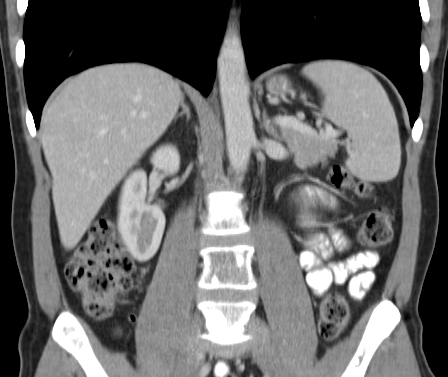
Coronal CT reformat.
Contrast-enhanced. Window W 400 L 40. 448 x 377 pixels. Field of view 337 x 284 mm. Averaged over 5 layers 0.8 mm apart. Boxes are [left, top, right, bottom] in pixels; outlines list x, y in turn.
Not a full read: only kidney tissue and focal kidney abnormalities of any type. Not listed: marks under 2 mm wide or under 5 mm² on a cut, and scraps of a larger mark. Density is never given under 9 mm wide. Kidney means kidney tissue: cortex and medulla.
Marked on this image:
Right kidney tissue: in two parts, outline [137, 170, 143, 170, 147, 176, 147, 190, 145, 200, 153, 205, 157, 204, 165, 217, 165, 229, 159, 247, 155, 255, 146, 260, 136, 259, 130, 255, 121, 235, 120, 224, 121, 190, 123, 188, 125, 180] and outline [162, 146, 173, 146, 180, 154, 179, 169, 171, 174, 164, 173, 159, 170, 150, 158, 155, 153, 155, 150]. Left kidney tissue: [300, 209, 316, 229].
No focal abnormality is marked in either kidney on this image.